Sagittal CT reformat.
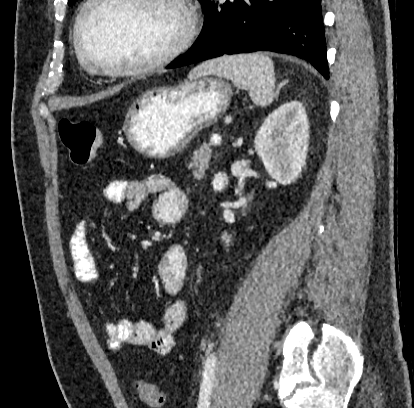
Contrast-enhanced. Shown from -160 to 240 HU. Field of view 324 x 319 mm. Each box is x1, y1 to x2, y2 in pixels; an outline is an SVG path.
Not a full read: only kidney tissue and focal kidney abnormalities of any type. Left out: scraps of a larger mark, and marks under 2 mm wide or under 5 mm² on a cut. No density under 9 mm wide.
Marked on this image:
Left kidney tissue: in two parts, x1=211 y1=174 x2=229 y2=188 and outline M291 102H299L302 104L305 110L309 126L307 135L305 164L298 177L292 183L284 185L276 180L264 165L256 140L258 138L259 131L268 117L274 111Z.
No focal lesion is recorded in the left kidney on this cut.